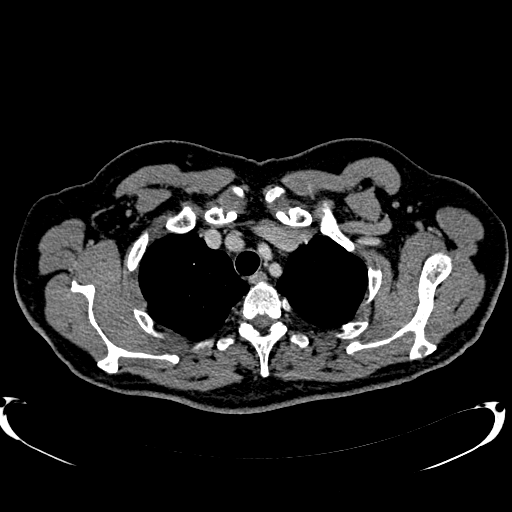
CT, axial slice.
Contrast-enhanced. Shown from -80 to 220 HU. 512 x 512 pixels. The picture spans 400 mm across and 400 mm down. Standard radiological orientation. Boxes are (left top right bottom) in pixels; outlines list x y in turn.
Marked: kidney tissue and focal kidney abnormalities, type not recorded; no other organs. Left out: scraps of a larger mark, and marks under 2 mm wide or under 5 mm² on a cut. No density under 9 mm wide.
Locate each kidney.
The slice lies above the level of the kidneys, by about 20 cm; no kidney tissue is cut.
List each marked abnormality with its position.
None.